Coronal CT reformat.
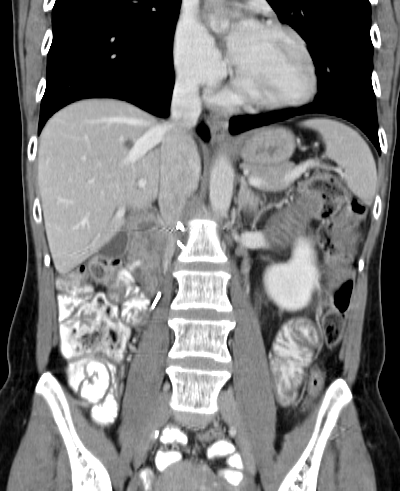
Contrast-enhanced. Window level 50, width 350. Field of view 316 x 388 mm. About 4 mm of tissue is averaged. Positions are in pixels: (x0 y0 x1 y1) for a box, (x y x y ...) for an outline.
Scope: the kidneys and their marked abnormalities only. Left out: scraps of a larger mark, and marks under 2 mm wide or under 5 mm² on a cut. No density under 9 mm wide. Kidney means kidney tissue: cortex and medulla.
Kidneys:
The right kidney is not seen on this cut. Left kidney (262 239 319 312).
No focal abnormality is recorded in the left kidney on this cut.